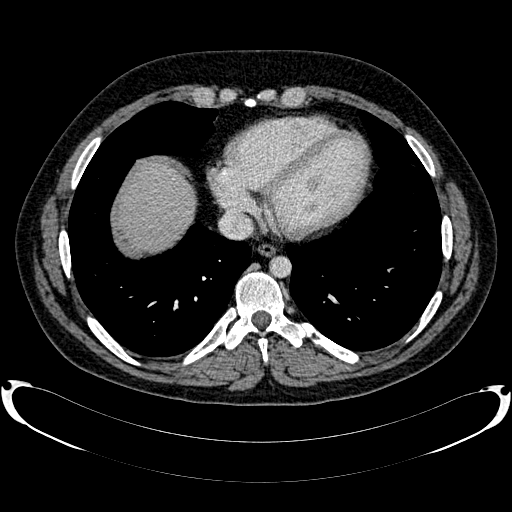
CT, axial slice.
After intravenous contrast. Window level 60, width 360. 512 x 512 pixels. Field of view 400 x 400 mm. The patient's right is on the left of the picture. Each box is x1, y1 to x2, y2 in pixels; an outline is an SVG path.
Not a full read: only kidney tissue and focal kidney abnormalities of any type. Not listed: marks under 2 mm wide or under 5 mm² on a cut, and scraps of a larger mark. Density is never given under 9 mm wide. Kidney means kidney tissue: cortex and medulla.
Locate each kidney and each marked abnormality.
This slice is roughly 9 cm above the level of the kidneys and shows no kidney.